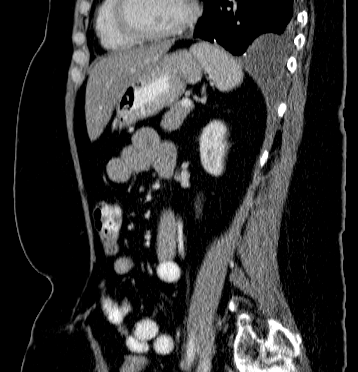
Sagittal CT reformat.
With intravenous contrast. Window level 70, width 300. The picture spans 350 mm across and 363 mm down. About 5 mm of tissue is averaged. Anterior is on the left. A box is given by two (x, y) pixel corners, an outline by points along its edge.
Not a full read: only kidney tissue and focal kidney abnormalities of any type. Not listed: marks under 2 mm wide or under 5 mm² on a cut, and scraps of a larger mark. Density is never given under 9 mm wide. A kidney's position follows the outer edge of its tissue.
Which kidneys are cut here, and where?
Left kidney tissue: (198, 118)-(230, 177).
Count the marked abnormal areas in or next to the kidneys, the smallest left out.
None.
The left kidney shows no marked focal abnormality here.